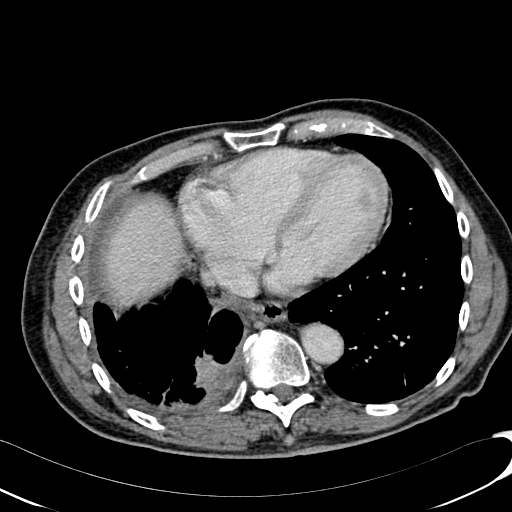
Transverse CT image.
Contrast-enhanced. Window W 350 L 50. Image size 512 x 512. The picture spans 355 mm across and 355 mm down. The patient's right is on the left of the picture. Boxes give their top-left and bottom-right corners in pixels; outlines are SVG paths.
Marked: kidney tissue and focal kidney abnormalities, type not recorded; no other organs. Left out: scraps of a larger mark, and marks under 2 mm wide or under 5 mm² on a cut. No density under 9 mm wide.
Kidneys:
No kidney is on this slice, which lies about 7 cm above the level of the kidneys.